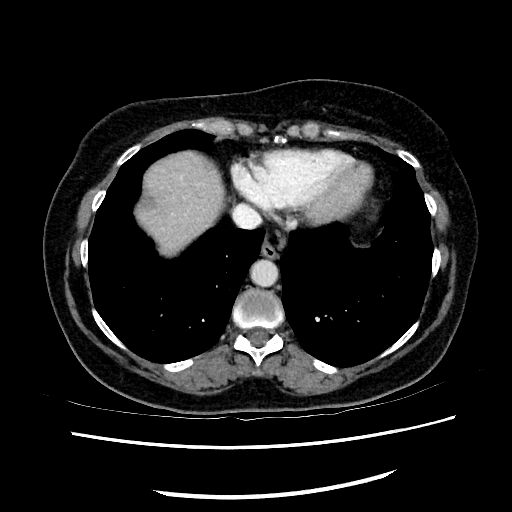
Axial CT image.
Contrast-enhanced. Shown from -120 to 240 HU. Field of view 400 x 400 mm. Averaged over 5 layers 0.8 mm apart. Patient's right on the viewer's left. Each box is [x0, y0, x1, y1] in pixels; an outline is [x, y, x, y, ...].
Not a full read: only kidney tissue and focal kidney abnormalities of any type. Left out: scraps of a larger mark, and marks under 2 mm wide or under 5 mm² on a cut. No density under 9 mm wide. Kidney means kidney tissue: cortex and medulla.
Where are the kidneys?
No kidney is on this slice, which lies roughly 4 cm above the level of the kidneys.
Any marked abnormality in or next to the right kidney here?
No.
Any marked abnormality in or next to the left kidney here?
No.